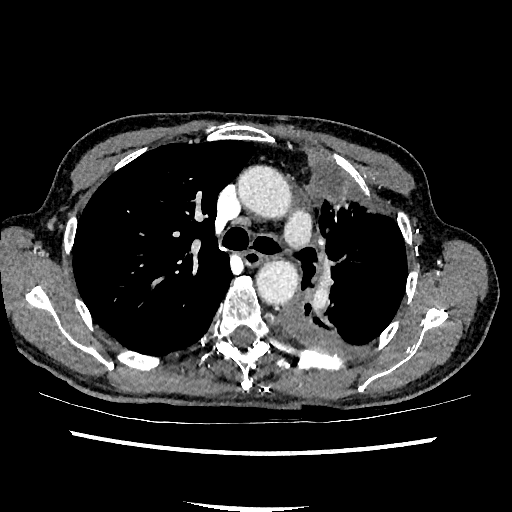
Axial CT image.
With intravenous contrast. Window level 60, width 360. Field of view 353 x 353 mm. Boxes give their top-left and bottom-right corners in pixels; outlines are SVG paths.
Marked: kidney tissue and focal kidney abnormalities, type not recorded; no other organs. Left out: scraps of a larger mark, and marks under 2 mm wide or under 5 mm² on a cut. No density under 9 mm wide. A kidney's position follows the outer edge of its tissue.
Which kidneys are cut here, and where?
The slice lies above the level of the kidneys, by about 16 cm; no kidney tissue is cut.
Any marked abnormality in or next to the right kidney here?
No.
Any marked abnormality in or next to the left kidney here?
No.